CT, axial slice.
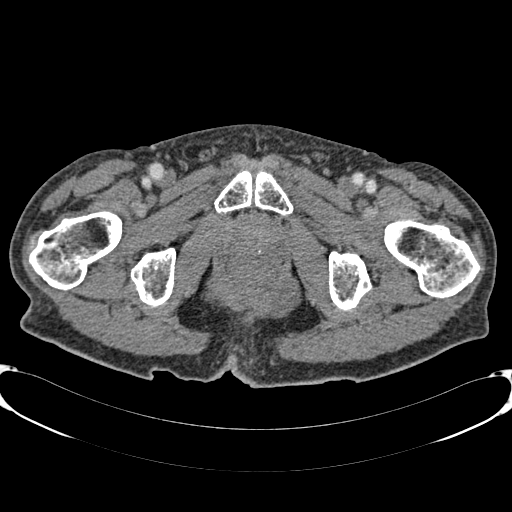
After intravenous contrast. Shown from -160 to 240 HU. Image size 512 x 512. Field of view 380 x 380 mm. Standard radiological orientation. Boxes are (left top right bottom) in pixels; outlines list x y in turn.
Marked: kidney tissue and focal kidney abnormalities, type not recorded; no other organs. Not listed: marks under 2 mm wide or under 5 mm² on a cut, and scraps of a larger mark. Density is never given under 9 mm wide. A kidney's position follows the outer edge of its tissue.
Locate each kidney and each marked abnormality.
This slice is roughly 23 cm below the level of the kidneys and shows no kidney.